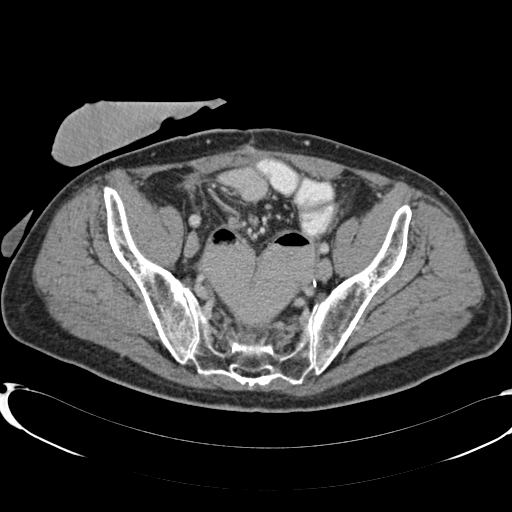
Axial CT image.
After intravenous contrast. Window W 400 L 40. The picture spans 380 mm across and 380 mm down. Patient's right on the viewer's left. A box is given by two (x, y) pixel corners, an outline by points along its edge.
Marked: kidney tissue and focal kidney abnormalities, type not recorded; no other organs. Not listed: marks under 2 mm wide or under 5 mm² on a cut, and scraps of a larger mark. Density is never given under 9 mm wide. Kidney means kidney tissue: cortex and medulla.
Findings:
No kidney is on this slice, which lies roughly 8 cm below the level of the kidney.